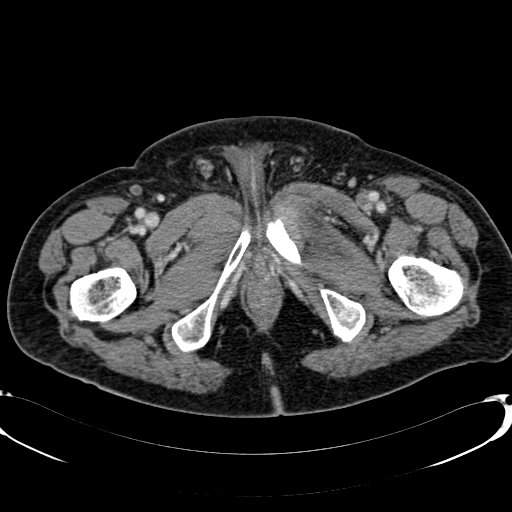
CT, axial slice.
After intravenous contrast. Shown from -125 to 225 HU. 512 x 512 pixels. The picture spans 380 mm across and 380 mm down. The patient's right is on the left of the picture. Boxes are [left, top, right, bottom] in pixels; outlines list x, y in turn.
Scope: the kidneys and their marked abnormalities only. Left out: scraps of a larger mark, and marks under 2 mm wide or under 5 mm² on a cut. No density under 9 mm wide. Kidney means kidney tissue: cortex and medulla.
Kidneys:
No kidney is on this slice, which lies roughly 22 cm below the level of the kidneys.